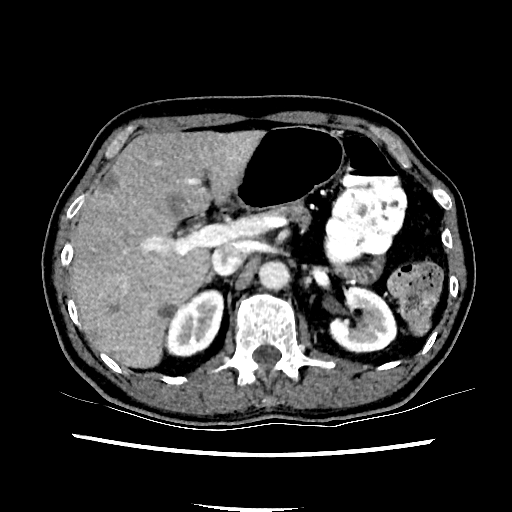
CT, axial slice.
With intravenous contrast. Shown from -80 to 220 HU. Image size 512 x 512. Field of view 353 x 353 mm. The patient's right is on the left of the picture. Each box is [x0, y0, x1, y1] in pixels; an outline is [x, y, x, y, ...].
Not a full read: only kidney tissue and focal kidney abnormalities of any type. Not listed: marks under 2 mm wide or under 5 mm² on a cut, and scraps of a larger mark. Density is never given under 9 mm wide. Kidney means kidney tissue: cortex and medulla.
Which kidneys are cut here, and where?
Right kidney tissue: outline [213, 290, 214, 292, 218, 292, 224, 299, 223, 316, 215, 338, 203, 350, 197, 351, 189, 356, 174, 355, 172, 352, 168, 350, 167, 345, 167, 335, 168, 331, 170, 330, 171, 321, 173, 320, 174, 315, 181, 306, 185, 305, 197, 294, 203, 292, 211, 292], cut through its upper pole. Left kidney tissue: outline [350, 287, 361, 287, 362, 289, 370, 290, 371, 292, 377, 294, 381, 299, 383, 299, 389, 306, 390, 311, 392, 312, 393, 317, 395, 318, 397, 333, 393, 341, 391, 341, 384, 349, 371, 352, 355, 352, 347, 350, 346, 348, 342, 347, 338, 342, 336, 342, 334, 337, 332, 336, 331, 322, 334, 319, 341, 319, 347, 325, 350, 325, 352, 328, 354, 328, 358, 324, 358, 321, 360, 320, 361, 316, 363, 315, 362, 310, 351, 309, 348, 306, 345, 290, 349, 289], cut through its mid portion.
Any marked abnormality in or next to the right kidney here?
No. The right kidney shows no marked focal abnormality here.
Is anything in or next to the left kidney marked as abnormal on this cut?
No. No focal abnormality is marked in the left kidney on this image.